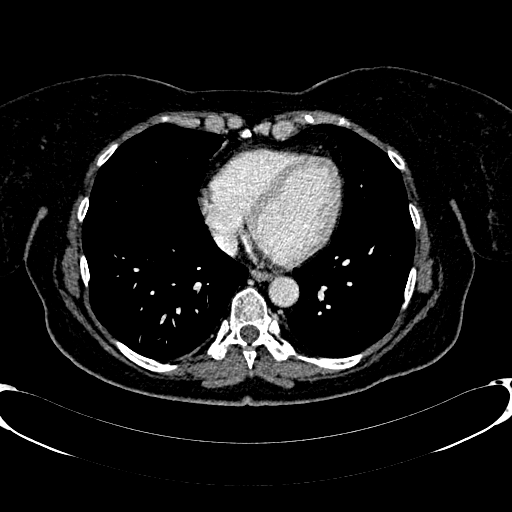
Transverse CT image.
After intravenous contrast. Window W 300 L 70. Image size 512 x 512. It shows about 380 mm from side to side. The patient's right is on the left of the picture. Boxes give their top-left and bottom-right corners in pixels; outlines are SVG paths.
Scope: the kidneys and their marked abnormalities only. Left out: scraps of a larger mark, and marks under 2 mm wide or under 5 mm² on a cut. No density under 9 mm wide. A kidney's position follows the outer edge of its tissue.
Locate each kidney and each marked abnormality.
This slice is about 9 cm above the level of the kidney and shows no kidney.